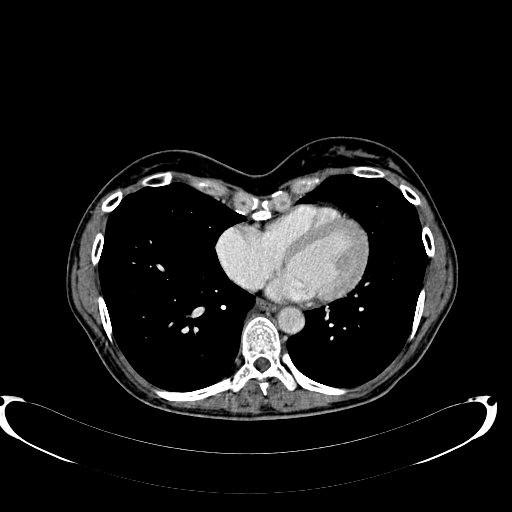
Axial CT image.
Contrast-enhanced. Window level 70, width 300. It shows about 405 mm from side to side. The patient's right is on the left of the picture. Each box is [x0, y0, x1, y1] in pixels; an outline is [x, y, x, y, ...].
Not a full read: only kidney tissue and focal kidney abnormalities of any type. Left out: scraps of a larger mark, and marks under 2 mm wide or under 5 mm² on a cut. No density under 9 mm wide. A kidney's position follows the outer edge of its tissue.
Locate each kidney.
This slice is roughly 9 cm above the level of the kidney and shows no kidney.
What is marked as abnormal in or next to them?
None.